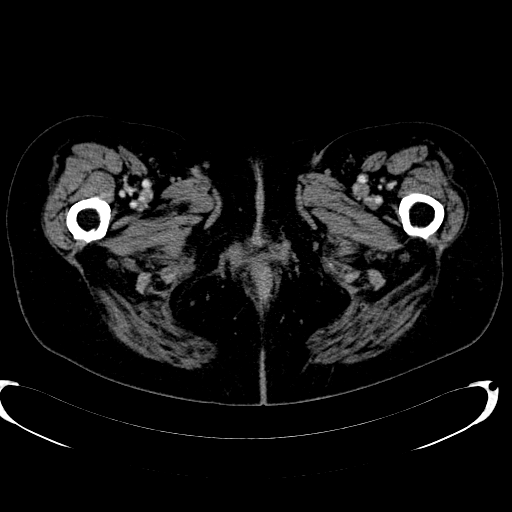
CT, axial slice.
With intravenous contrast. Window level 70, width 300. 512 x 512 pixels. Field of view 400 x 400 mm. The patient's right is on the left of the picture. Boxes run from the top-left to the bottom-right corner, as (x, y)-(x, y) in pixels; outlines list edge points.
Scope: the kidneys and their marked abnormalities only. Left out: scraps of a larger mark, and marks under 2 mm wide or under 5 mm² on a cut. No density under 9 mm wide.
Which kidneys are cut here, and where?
No kidney is on this slice, which lies about 21 cm below the level of the kidneys.
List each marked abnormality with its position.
None.